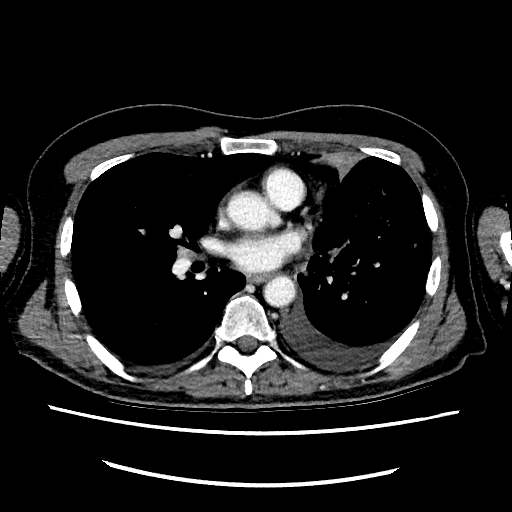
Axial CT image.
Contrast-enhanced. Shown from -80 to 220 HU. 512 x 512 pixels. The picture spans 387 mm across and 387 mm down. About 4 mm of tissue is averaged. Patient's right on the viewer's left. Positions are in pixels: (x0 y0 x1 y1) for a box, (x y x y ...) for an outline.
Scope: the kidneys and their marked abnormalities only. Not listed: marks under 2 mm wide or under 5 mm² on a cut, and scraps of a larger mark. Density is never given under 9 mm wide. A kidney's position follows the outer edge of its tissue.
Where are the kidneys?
The slice lies above the level of the kidney, by about 14 cm; no kidney tissue is cut.
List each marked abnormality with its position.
None.